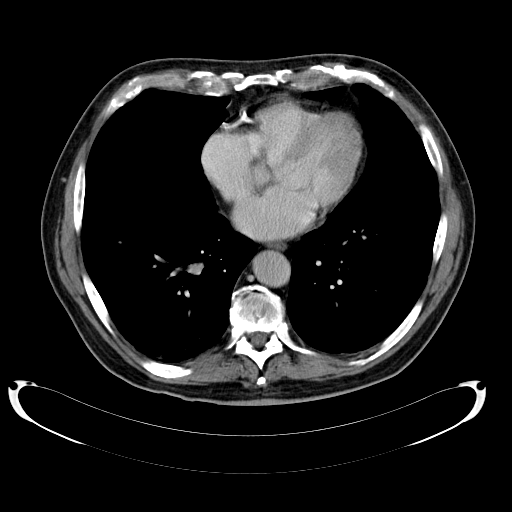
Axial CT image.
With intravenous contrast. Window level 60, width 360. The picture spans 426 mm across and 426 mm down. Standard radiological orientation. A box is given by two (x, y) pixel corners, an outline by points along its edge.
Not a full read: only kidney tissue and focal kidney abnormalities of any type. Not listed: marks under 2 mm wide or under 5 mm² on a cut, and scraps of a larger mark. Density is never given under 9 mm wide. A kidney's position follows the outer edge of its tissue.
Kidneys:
This slice is roughly 8 cm above the level of the kidneys and shows no kidney.